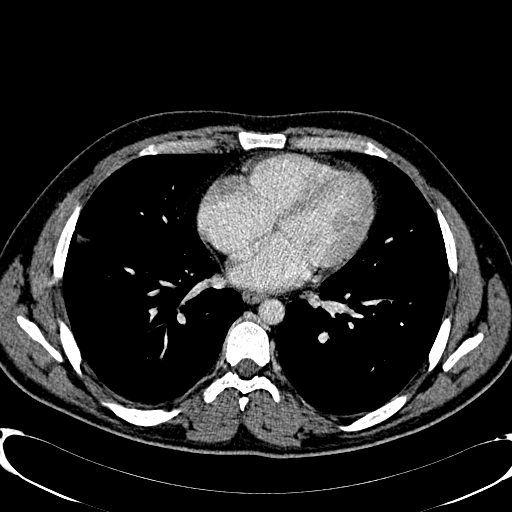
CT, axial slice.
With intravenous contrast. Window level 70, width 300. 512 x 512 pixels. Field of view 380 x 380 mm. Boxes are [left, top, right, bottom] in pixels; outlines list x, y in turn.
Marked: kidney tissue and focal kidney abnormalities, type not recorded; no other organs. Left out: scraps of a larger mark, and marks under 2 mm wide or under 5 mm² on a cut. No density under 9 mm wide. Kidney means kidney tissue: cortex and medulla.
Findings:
The slice lies above the level of the kidneys, by roughly 9 cm; no kidney tissue is cut.